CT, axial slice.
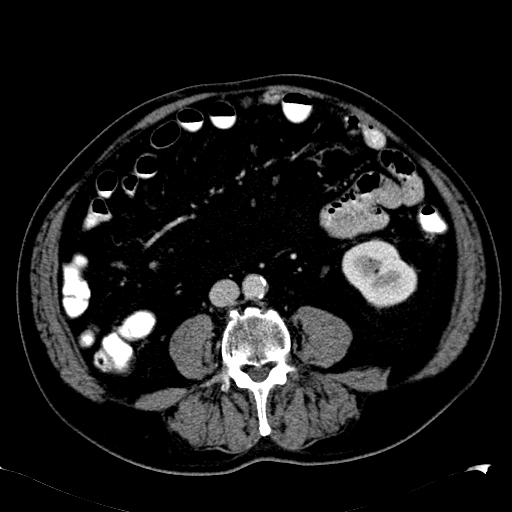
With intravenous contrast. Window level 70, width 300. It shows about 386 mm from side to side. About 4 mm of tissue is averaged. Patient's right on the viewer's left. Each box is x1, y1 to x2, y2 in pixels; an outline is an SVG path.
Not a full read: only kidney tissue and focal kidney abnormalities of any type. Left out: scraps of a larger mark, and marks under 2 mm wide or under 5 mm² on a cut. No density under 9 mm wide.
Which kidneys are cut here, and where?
The right kidney is not seen on this cut. Left kidney x1=340 y1=238 x2=420 y2=310, cut through its lower pole.
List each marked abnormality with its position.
The left kidney shows no marked focal lesion here.